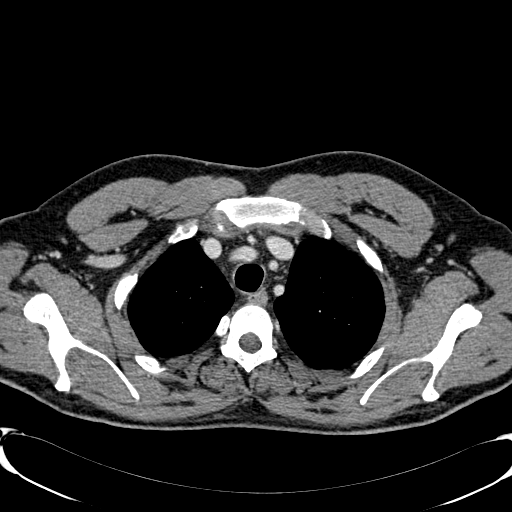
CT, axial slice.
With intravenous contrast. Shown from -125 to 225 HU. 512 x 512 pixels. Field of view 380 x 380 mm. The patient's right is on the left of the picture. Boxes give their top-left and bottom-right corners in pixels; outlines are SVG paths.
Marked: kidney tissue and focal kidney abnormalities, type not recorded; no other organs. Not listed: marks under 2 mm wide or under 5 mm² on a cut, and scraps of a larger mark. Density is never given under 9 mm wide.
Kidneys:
This slice is about 21 cm above the level of the kidneys and shows no kidney.